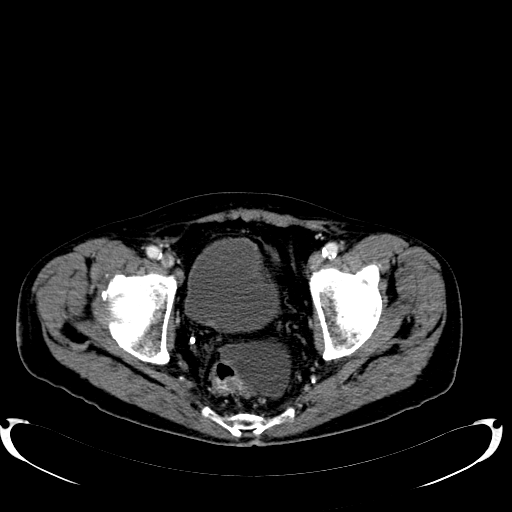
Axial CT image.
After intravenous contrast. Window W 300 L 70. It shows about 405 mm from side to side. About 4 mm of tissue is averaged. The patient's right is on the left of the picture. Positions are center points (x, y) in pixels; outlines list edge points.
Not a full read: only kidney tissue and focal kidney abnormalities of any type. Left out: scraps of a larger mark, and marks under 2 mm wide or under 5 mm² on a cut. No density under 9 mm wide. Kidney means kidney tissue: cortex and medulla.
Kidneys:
This slice is about 13 cm below the level of the kidney and shows no kidney.